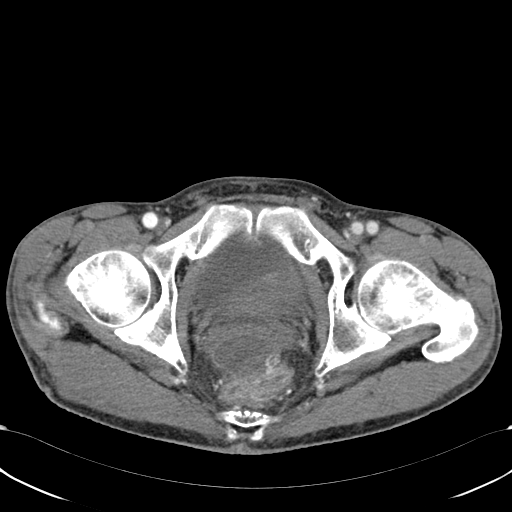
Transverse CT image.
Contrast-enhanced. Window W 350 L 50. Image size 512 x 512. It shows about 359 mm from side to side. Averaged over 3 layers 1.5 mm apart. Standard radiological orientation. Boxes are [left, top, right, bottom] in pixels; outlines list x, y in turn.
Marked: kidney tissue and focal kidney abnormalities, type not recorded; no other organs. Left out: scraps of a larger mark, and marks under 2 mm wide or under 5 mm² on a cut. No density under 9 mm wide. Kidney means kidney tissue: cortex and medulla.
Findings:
No kidney is on this slice, which lies about 16 cm below the level of the kidney.